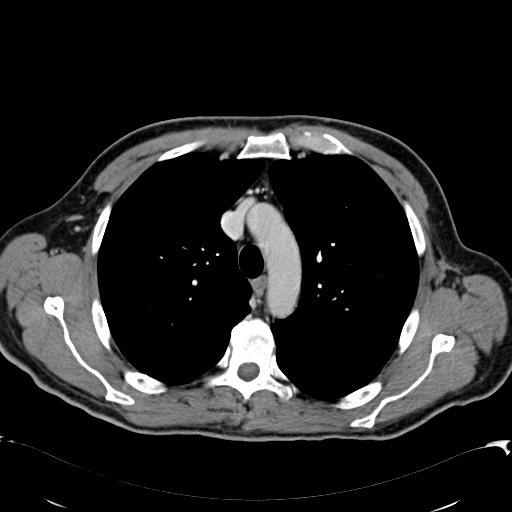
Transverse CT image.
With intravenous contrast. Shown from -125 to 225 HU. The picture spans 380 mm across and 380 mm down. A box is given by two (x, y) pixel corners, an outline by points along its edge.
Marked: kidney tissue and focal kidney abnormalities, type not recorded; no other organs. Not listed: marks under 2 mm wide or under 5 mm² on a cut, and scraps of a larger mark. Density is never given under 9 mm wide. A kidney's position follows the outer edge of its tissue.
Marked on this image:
This slice is about 18 cm above the level of the kidneys and shows no kidney.